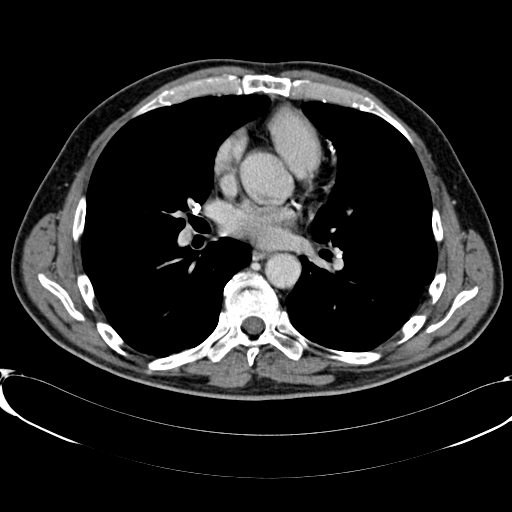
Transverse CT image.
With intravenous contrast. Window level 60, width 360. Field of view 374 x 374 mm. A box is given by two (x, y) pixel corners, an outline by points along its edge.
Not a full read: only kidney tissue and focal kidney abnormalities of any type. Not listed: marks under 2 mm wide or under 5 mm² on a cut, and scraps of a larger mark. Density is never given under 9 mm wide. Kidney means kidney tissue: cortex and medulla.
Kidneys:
This slice is about 12 cm above the level of the kidneys and shows no kidney.